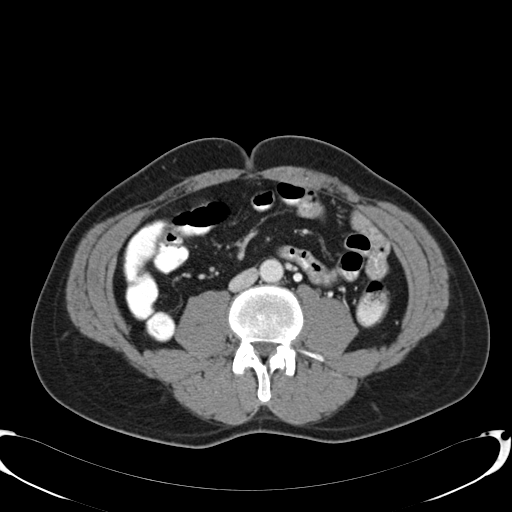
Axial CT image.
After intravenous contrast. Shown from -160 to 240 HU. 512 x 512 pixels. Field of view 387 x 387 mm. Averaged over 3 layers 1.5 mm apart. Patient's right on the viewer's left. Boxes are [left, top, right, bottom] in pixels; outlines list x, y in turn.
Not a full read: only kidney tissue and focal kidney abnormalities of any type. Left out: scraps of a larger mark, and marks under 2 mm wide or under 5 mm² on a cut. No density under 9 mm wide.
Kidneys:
This slice is about 4 cm below the level of the kidney and shows no kidney.